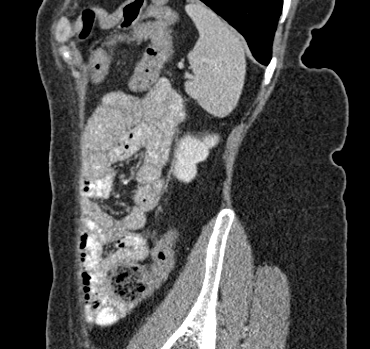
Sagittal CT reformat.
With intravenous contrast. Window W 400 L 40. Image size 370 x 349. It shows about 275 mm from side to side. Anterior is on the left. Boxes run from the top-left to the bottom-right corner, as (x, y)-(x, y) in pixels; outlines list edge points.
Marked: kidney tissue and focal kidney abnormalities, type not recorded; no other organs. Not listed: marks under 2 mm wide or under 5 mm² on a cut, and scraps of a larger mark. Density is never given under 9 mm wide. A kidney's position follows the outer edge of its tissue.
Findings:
Left kidney tissue: (171, 132)-(221, 184).
No focal abnormality is marked in the left kidney on this image.